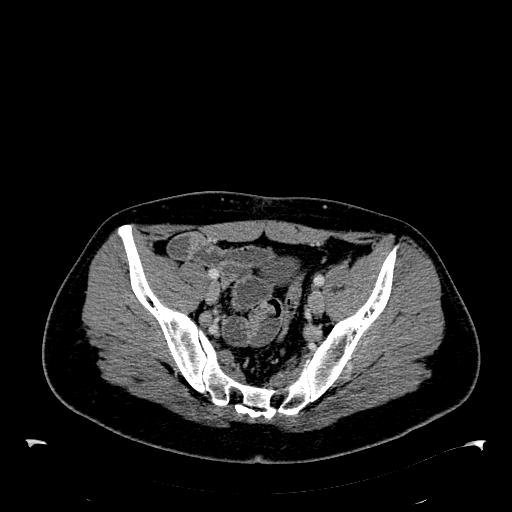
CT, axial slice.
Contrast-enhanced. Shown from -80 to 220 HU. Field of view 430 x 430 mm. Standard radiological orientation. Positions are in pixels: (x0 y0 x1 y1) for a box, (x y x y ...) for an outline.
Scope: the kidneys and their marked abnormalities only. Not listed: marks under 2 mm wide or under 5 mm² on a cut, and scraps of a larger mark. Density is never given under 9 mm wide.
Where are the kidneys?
The slice lies below the level of the kidneys, by roughly 14 cm; no kidney tissue is cut.
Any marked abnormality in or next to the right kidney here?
No.
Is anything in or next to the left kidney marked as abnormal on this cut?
No.